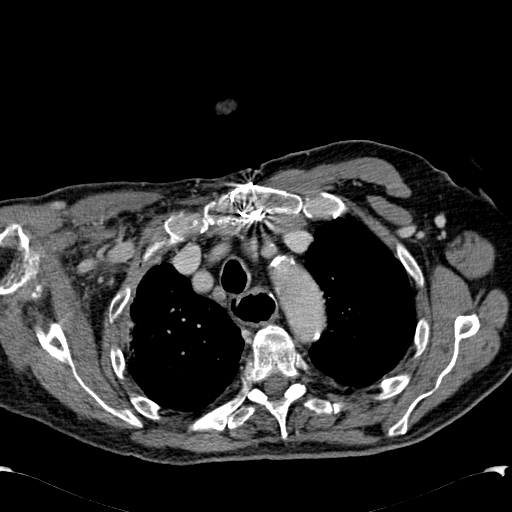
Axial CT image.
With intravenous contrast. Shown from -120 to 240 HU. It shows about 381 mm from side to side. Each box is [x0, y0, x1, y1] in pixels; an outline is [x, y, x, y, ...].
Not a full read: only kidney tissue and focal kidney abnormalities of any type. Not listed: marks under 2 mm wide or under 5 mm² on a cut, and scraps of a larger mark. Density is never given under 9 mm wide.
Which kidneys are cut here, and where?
No kidney is on this slice, which lies roughly 21 cm above the level of the kidneys.
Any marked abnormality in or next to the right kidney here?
No.
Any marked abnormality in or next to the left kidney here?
No.